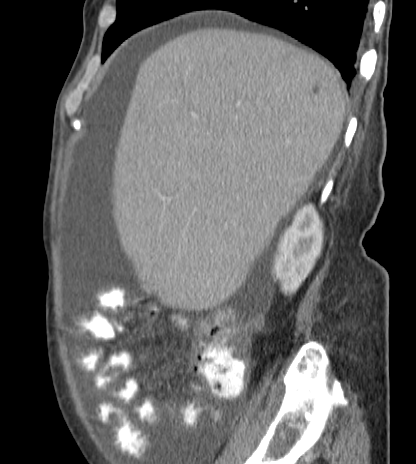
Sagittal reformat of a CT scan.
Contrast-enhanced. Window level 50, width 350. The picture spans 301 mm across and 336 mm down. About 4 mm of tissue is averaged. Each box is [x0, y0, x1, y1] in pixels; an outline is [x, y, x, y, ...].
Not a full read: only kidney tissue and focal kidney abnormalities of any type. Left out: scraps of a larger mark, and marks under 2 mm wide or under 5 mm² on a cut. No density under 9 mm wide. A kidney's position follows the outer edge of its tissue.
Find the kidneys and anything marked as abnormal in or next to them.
Right kidney tissue: outline [309, 204, 313, 205, 323, 222, 323, 249, 321, 256, 301, 286, 294, 292, 286, 294, 281, 289, 279, 281, 273, 275, 274, 257, 277, 253, 280, 239, 283, 233, 290, 226, 297, 212, 303, 206].
No abnormality is recorded in the right kidney on this cut.